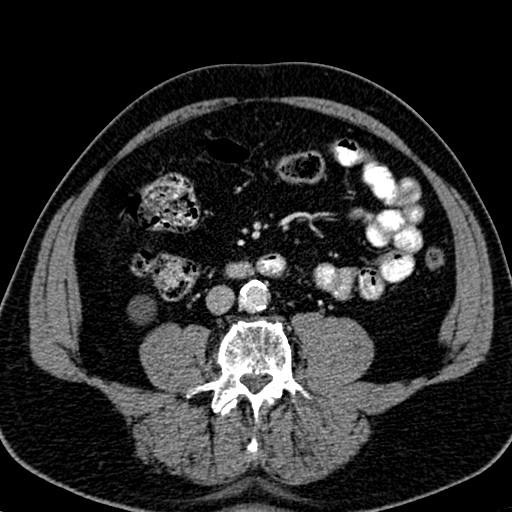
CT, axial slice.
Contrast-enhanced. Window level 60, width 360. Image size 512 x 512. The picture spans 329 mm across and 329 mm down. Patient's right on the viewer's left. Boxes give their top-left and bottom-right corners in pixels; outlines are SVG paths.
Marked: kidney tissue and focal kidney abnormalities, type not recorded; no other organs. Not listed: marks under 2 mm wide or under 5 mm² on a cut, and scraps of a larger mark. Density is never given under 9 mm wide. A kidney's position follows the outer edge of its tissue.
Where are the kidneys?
No right kidney tissue is outlined on this cut, only the focal abnormality. The left kidney is not seen on this cut.
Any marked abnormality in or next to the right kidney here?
Yes. Focal abnormality of the right kidney, 19 mm, at x1=127 y1=294 x2=157 y2=324.
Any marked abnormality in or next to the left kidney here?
No.